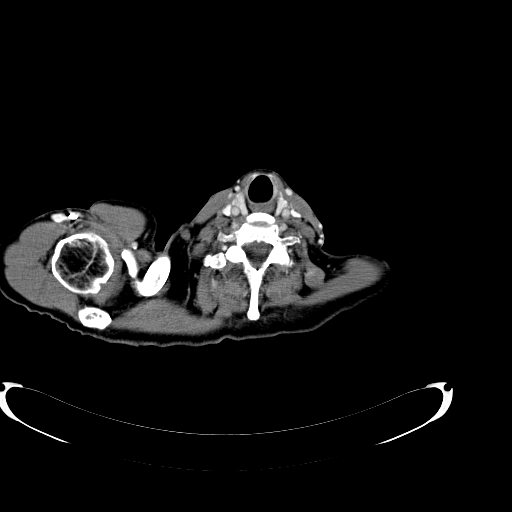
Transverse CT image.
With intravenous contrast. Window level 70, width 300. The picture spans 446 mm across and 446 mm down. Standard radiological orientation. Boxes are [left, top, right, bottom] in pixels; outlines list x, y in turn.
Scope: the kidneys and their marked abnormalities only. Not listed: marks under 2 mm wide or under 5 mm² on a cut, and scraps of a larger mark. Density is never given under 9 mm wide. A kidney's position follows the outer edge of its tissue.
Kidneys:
This slice is roughly 31 cm above the level of the kidneys and shows no kidney.